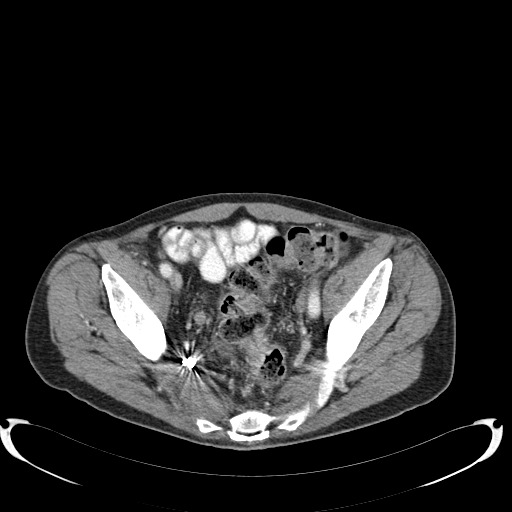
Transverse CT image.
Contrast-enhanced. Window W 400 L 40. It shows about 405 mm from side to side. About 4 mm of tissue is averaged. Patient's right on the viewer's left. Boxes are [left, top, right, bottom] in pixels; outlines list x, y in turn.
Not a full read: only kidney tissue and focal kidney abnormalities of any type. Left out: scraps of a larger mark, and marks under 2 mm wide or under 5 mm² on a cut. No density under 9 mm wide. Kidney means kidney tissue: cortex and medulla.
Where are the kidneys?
The slice lies below the level of the kidney, by about 10 cm; no kidney tissue is cut.
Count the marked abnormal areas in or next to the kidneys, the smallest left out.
None.